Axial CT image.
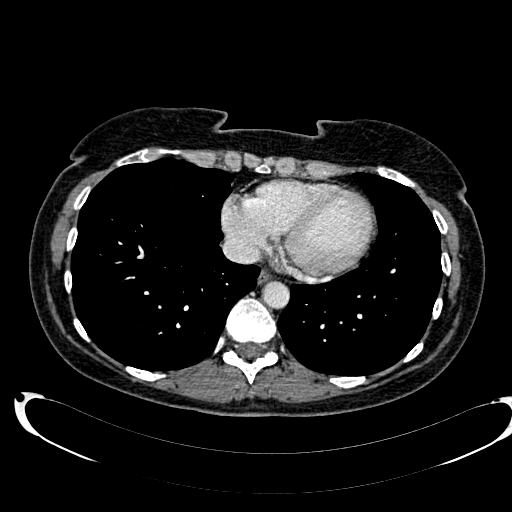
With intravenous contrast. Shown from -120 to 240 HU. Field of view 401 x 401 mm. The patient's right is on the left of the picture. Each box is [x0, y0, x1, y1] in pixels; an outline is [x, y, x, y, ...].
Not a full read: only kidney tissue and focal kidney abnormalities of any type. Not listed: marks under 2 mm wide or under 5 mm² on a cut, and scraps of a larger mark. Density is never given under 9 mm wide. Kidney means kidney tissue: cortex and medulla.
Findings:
No kidney is on this slice, which lies roughly 8 cm above the level of the kidneys.